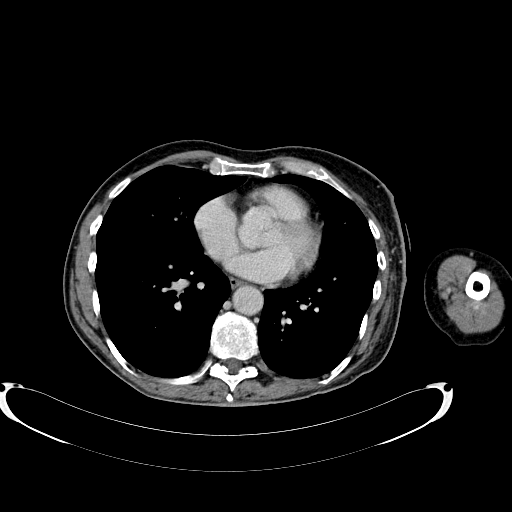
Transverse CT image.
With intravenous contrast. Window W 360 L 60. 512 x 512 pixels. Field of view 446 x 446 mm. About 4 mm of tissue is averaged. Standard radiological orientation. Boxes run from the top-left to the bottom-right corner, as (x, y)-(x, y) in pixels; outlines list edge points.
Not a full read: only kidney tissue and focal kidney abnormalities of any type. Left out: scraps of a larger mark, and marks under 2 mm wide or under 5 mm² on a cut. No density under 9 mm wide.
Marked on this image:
This slice is about 10 cm above the level of the kidneys and shows no kidney.